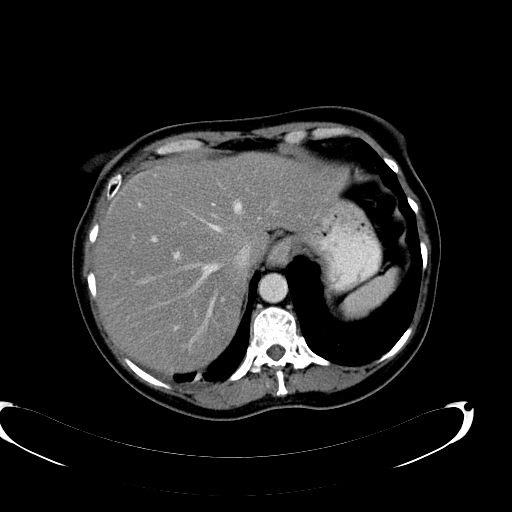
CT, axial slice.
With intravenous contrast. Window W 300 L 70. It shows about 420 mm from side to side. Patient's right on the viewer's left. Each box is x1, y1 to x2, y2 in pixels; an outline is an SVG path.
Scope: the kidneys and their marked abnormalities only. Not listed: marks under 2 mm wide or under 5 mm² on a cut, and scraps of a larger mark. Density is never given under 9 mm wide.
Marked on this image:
No kidney is on this slice, which lies roughly 3 cm above the level of the kidneys.